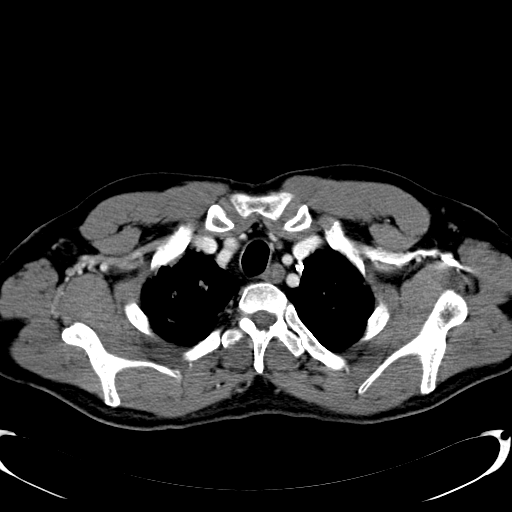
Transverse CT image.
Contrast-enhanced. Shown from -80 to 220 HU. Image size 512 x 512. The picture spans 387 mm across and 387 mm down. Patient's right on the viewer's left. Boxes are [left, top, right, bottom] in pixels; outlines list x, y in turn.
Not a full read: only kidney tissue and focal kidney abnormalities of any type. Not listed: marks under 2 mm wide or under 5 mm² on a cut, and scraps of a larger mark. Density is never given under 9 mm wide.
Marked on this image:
The slice lies above the level of the kidney, by about 22 cm; no kidney tissue is cut.